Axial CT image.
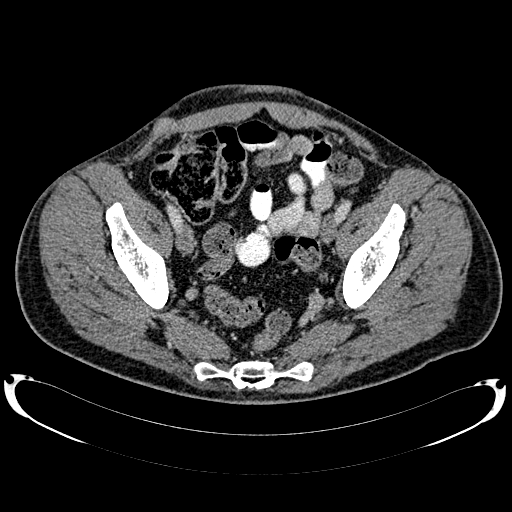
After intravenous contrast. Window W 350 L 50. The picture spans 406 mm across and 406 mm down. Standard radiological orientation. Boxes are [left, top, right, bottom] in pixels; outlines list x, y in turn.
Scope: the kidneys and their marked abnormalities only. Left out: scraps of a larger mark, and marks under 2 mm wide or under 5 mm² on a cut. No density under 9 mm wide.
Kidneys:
No kidney is on this slice, which lies about 13 cm below the level of the kidneys.